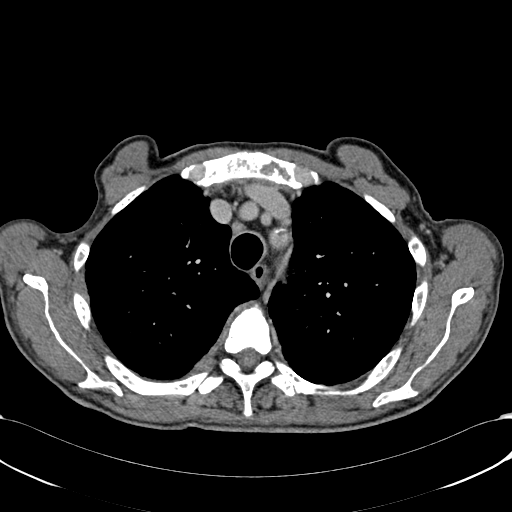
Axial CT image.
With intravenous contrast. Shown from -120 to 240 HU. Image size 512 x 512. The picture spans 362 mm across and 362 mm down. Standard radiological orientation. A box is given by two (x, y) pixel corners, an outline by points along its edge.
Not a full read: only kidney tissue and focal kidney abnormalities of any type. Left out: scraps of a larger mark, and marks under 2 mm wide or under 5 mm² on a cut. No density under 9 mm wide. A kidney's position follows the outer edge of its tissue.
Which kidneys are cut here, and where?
No kidney is on this slice, which lies roughly 23 cm above the level of the kidneys.
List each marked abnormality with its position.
None.